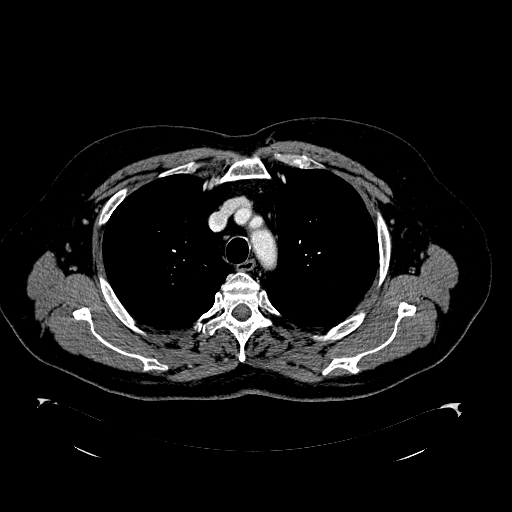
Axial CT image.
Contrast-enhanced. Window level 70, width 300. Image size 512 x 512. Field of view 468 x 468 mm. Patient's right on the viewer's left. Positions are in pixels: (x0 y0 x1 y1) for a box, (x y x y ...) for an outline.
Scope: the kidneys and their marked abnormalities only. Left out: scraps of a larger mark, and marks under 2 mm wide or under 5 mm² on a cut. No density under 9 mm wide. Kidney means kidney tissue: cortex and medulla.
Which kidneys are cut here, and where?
This slice is roughly 20 cm above the level of the kidneys and shows no kidney.
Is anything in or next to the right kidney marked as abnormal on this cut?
No.
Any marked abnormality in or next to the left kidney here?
No.